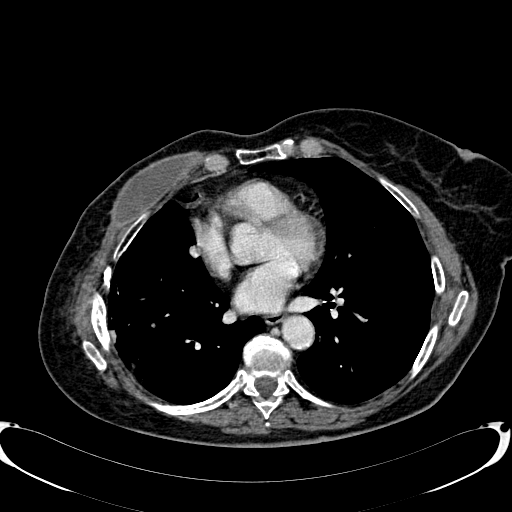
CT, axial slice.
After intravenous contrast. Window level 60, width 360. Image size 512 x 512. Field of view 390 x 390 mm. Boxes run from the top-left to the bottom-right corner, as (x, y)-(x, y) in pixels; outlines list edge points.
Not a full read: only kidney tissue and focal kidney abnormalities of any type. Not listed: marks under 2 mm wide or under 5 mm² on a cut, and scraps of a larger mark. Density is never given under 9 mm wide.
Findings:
This slice is roughly 12 cm above the level of the kidney and shows no kidney.